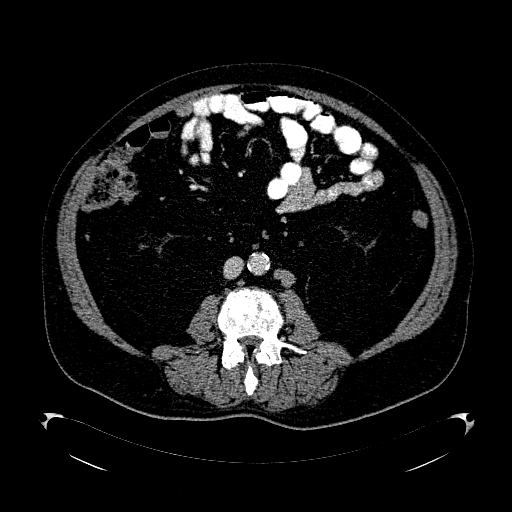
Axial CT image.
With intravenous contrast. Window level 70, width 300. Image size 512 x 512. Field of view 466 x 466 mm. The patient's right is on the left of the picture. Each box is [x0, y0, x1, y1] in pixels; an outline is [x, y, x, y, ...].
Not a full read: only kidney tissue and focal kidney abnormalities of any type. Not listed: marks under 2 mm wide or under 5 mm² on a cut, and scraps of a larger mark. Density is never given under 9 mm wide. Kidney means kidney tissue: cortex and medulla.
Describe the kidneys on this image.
This slice is less than 3 cm below the level of the kidneys and shows no kidney.